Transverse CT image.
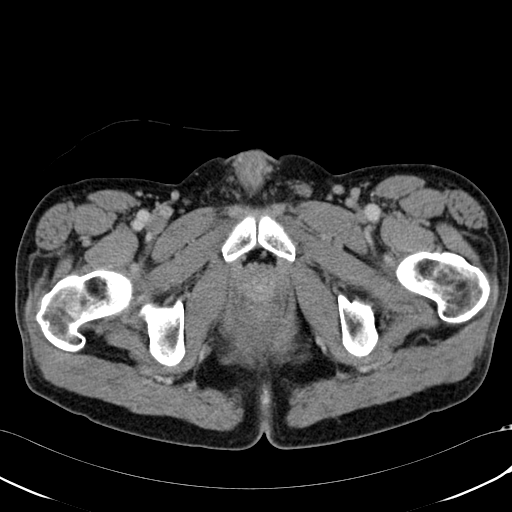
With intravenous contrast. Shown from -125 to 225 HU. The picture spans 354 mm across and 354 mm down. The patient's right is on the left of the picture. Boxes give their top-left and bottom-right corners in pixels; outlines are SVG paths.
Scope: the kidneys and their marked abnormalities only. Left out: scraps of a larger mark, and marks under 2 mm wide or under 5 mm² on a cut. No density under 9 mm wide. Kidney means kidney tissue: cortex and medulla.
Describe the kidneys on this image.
No kidney is on this slice, which lies roughly 20 cm below the level of the kidneys.